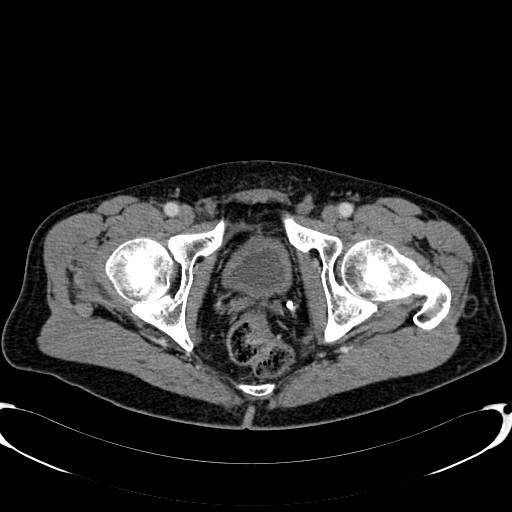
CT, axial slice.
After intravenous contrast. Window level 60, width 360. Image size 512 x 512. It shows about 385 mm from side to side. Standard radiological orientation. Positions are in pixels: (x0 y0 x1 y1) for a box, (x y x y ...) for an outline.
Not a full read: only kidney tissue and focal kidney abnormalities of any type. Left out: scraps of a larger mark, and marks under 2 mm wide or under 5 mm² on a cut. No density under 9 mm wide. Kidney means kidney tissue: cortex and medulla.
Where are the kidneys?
The slice lies below the level of the kidneys, by about 16 cm; no kidney tissue is cut.
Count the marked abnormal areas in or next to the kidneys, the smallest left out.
None.